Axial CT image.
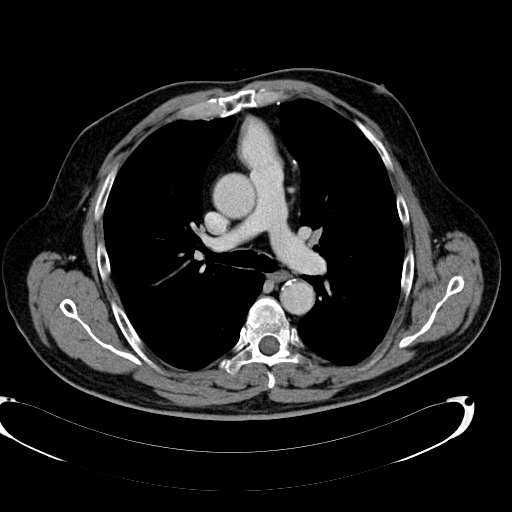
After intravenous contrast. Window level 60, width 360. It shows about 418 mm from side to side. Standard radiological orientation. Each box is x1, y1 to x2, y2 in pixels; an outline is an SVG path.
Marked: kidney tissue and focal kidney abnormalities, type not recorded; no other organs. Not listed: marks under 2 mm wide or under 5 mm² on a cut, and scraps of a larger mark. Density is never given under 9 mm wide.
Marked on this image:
The slice lies above the level of the kidneys, by about 17 cm; no kidney tissue is cut.